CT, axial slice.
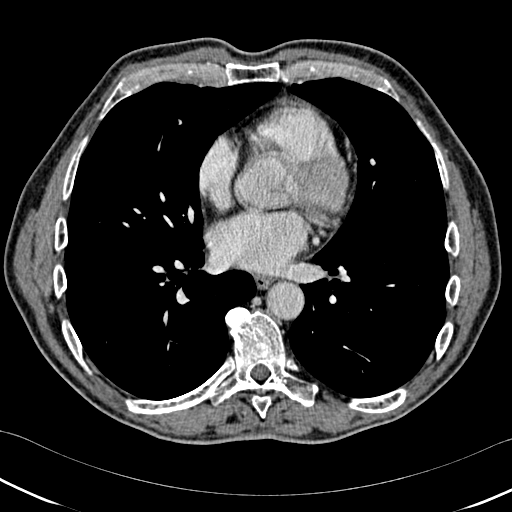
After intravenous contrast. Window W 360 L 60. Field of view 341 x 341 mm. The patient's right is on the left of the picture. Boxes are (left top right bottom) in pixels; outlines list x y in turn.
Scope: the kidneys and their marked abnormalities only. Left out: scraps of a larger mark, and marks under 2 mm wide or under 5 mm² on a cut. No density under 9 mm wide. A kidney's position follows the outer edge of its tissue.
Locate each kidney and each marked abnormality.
The slice lies above the level of the kidneys, by about 9 cm; no kidney tissue is cut.